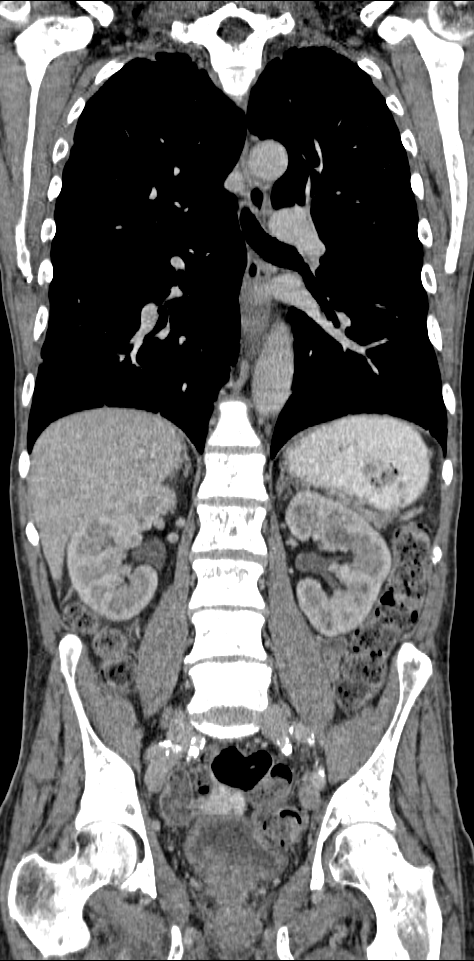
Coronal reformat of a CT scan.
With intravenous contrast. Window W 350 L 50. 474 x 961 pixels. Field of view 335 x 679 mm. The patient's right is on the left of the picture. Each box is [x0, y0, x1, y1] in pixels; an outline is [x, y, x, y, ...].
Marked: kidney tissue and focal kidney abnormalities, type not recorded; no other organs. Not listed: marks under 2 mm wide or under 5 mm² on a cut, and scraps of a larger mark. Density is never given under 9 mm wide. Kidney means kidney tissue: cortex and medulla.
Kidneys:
Right kidney tissue: [64, 484, 178, 624]. Left kidney tissue: outline [305, 490, 313, 492, 315, 494, 319, 494, 327, 499, 330, 499, 350, 509, 363, 518, 372, 528, 385, 539, 390, 552, 390, 561, 392, 563, 390, 571, 381, 585, 375, 603, 365, 621, 355, 630, 347, 632, 345, 634, 341, 634, 339, 636, 323, 636, 311, 624, 307, 616, 302, 612, 302, 608, 299, 605, 297, 584, 302, 579, 318, 579, 326, 596, 333, 596, 335, 594, 334, 590, 346, 590, 347, 588, 345, 584, 342, 581, 339, 581, 337, 575, 343, 569, 340, 565, 350, 564, 353, 561, 353, 551, 349, 549, 343, 549, 339, 545, 344, 542, 347, 535, 346, 532, 343, 530, 341, 526, 332, 526, 330, 528, 330, 541, 332, 543, 335, 543, 337, 546, 336, 547, 329, 547, 327, 545, 315, 543, 313, 537, 311, 537, 308, 541, 301, 541, 293, 536, 293, 532, 286, 526, 285, 516, 289, 506, 290, 499, 299, 492, 303, 492].
[{"finding": "lesion", "kidney": "left", "size": "14 x 13 mm", "density": "mean about 35 HU, darker than the nearby kidney tissue (about 75 HU)", "location": "[329, 525, 348, 546]"}]
The right kidney shows no marked lesion here.